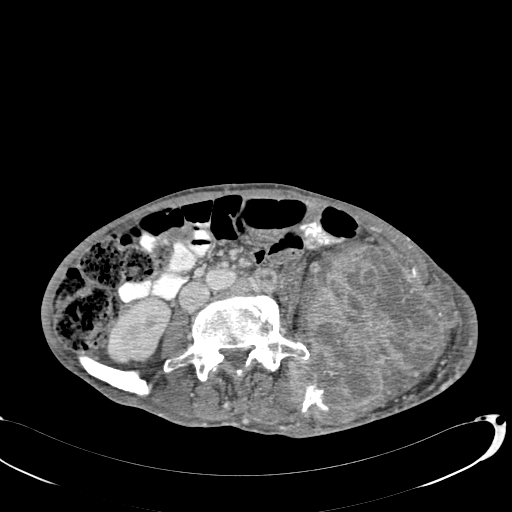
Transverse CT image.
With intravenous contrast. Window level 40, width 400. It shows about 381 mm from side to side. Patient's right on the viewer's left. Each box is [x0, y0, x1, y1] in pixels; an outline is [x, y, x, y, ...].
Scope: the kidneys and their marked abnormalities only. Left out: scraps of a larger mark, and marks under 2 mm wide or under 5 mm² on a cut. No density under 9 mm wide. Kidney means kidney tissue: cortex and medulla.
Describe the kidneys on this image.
Right kidney tissue: [106, 297, 173, 363], cut through its lower pole. No left kidney on this image.
The right kidney shows no marked lesion here.